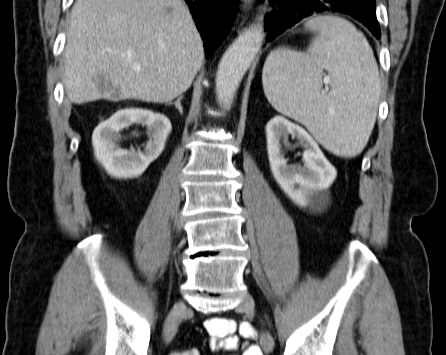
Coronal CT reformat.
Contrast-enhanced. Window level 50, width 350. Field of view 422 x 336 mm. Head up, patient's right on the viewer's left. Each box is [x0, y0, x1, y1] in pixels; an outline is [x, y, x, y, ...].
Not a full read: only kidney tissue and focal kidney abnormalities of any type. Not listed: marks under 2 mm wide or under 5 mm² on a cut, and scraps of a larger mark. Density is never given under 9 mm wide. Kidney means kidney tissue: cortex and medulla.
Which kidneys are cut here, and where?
Right kidney tissue: outline [122, 108, 141, 108, 153, 111, 155, 113, 163, 114, 168, 117, 171, 123, 171, 131, 166, 145, 158, 158, 146, 168, 139, 177, 133, 179, 117, 179, 112, 177, 99, 163, 96, 158, 93, 146, 93, 135, 98, 125, 103, 120, 107, 119, 116, 111]. Left kidney tissue: outline [277, 114, 286, 117, 293, 123, 302, 127, 307, 132, 310, 139, 316, 145, 319, 146, 330, 163, 337, 170, 337, 176, 329, 190, 319, 190, 314, 188, 310, 191, 305, 208, 297, 205, 290, 199, 282, 188, 277, 184, 270, 168, 267, 152, 266, 125, 269, 120].
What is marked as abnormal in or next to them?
7 by 6 mm lesion of the left kidney, at [292, 181, 301, 190].
26 by 24 mm lesion of the left kidney, lateral lower pole, outline [314, 188, 320, 190, 327, 190, 330, 193, 329, 195, 330, 196, 329, 206, 326, 210, 322, 212, 318, 213, 311, 212, 306, 208, 310, 189]; mean about 10 HU, lower than the kidney tissue beside it (about 110 HU).